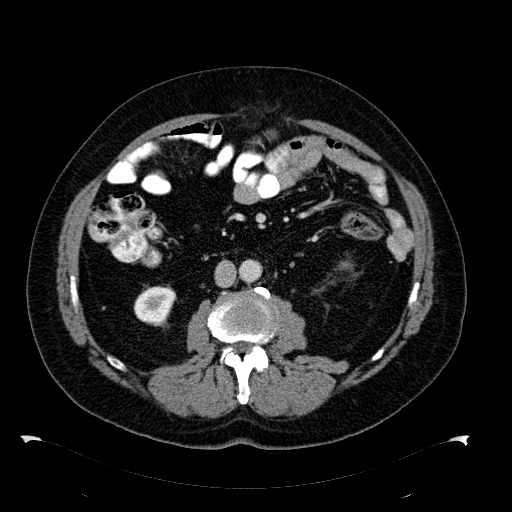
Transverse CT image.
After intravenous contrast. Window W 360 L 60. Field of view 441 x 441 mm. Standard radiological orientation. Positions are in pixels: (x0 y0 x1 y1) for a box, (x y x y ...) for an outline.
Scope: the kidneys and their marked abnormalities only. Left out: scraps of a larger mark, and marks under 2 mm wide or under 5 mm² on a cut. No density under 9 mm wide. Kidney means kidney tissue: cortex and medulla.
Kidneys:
Right kidney tissue: (133 285 177 327), at the level of its lower third. The left kidney is barely touched by this cut.
No focal lesion is recorded in the right kidney on this cut.